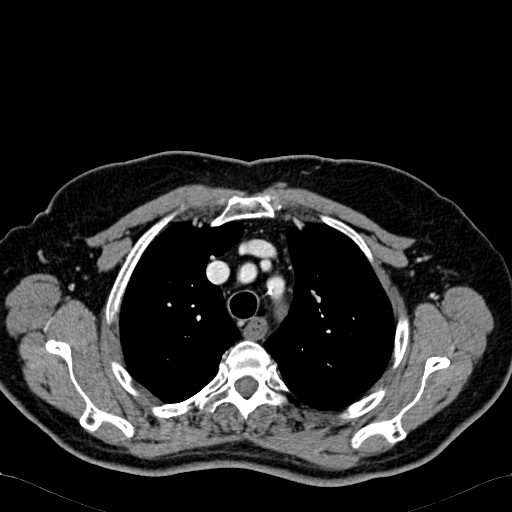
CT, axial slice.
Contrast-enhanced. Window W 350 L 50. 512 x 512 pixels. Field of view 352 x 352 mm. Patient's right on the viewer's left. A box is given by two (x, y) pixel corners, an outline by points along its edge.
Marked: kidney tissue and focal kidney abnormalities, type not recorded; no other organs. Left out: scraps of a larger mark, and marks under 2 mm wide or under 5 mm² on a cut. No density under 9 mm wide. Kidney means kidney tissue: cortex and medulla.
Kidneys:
This slice is roughly 21 cm above the level of the kidney and shows no kidney.